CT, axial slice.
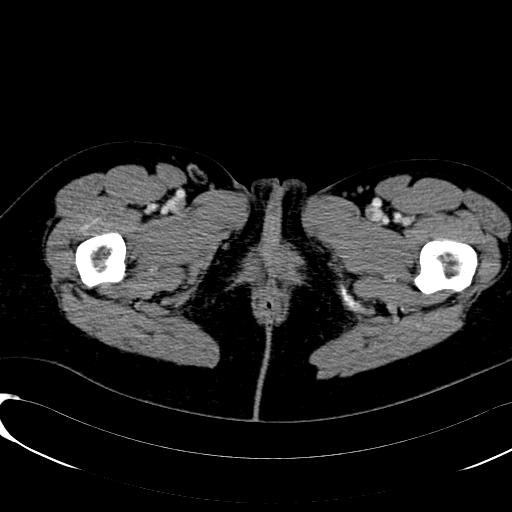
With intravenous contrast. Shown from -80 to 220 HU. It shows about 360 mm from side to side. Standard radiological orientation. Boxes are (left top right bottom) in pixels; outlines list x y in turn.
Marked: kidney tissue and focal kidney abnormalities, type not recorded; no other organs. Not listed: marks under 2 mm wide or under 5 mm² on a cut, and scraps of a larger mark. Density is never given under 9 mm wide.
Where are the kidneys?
This slice is roughly 22 cm below the level of the kidneys and shows no kidney.
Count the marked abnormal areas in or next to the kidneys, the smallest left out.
None.